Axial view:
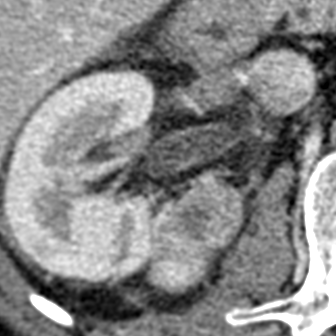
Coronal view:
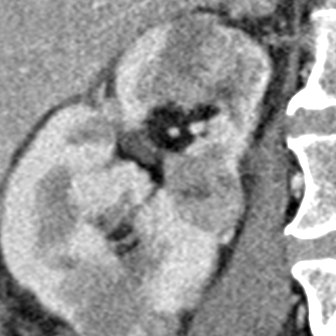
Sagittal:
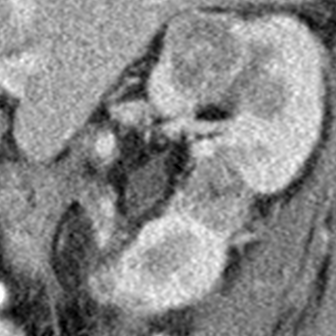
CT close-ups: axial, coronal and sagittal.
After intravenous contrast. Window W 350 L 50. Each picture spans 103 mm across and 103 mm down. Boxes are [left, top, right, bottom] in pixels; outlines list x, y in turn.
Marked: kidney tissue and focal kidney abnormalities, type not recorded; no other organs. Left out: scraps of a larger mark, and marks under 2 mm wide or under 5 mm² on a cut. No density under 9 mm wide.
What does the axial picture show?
Right kidney tissue: outline [103, 71, 138, 71, 142, 73, 152, 84, 153, 105, 147, 113, 146, 125, 133, 145, 123, 147, 100, 145, 94, 151, 86, 155, 80, 155, 74, 163, 74, 183, 90, 195, 107, 203, 144, 202, 150, 205, 159, 216, 165, 213, 166, 231, 176, 241, 193, 247, 218, 247, 219, 254, 203, 268, 199, 274, 199, 278, 188, 287, 166, 287, 162, 285, 153, 278, 152, 267, 144, 267, 140, 270, 141, 272, 126, 273, 126, 276, 115, 280, 101, 281, 82, 281, 70, 278, 64, 273, 50, 272, 45, 268, 41, 268, 44, 264, 43, 262, 39, 261, 39, 255, 44, 251, 42, 247, 38, 246, 34, 250, 35, 253, 30, 255, 16, 239, 10, 228, 5, 213, 7, 178, 11, 168, 11, 158, 15, 157, 15, 152, 18, 149, 22, 131, 26, 123, 60, 88, 81, 76]; the slice crosses its middle third.
[{"finding": "abnormality", "kidney": "right", "notes": "seen only at its margin on this cut", "location": "[32, 243, 46, 258]"},
{"finding": "abnormality", "kidney": "right", "site": "medial part", "size": "26 mm", "density": "mean about 65 HU, hypodense to the adjacent parenchyma (105 HU)", "location": "[164, 179, 245, 250]"}]
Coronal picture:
Right kidney tissue: outline [203, 18, 215, 18, 240, 30, 256, 46, 264, 51, 272, 66, 272, 76, 264, 91, 261, 118, 248, 139, 240, 157, 241, 183, 238, 185, 233, 184, 231, 179, 234, 175, 225, 169, 222, 162, 210, 157, 205, 150, 199, 150, 193, 155, 184, 153, 185, 147, 196, 142, 205, 134, 213, 111, 210, 105, 156, 108, 142, 120, 140, 128, 126, 134, 117, 143, 116, 151, 124, 159, 145, 169, 158, 192, 165, 193, 184, 210, 189, 218, 201, 227, 210, 230, 223, 226, 228, 226, 229, 229, 219, 243, 209, 251, 207, 272, 178, 317, 168, 313, 153, 312, 146, 307, 149, 296, 141, 291, 143, 286, 141, 281, 147, 275, 146, 274, 133, 273, 117, 268, 102, 268, 84, 271, 78, 277, 63, 284, 64, 288, 68, 292, 66, 296, 68, 300, 72, 304, 83, 305, 78, 313, 78, 317, 82, 326, 77, 328, 56, 313, 16, 278, 7, 263, 0, 244, 0, 212, 11, 178, 30, 144, 63, 106, 74, 102, 98, 100, 115, 93, 117, 89, 118, 69, 124, 56, 129, 48, 147, 30, 175, 20, 177, 25, 172, 34, 173, 40, 180, 45, 189, 45, 200, 41, 211, 33, 211, 29, 207, 25, 202, 24].
[{"finding": "abnormality", "kidney": "right", "notes": "cut off by the picture's edge", "location": "[60, 266, 178, 335]"},
{"finding": "abnormality", "kidney": "right", "site": "medial middle third", "size": "29 mm", "location": "[162, 147, 245, 232]"},
{"finding": "abnormality", "kidney": "right", "site": "upper third", "size": "13 mm", "location": "[168, 20, 215, 54]"}]
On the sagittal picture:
Right kidney tissue: in two parts, outline [178, 192, 182, 194, 185, 210, 213, 227, 232, 229, 239, 223, 246, 223, 247, 227, 220, 253, 219, 273, 197, 303, 178, 312, 168, 312, 151, 317, 140, 316, 126, 308, 119, 301, 108, 300, 102, 296, 98, 288, 99, 283, 106, 271, 137, 241, 149, 221, 161, 214, 173, 196] and outline [277, 13, 286, 14, 292, 21, 309, 30, 323, 50, 322, 110, 320, 122, 313, 135, 303, 170, 284, 186, 257, 197, 248, 193, 245, 190, 245, 186, 228, 172, 231, 166, 229, 160, 231, 158, 243, 157, 251, 153, 247, 149, 232, 147, 217, 148, 211, 157, 203, 157, 198, 160, 193, 158, 195, 143, 200, 140, 214, 138, 225, 124, 231, 108, 228, 105, 199, 107, 194, 111, 195, 116, 192, 120, 184, 122, 174, 121, 153, 105, 150, 81, 154, 67, 163, 58, 164, 37, 168, 29, 182, 23, 184, 25, 182, 31, 184, 38, 182, 41, 212, 41, 226, 32, 224, 26, 216, 24, 217, 18, 261, 18].
[{"finding": "abnormality", "kidney": "right", "size": "18 mm", "location": "[142, 233, 193, 288]"},
{"finding": "abnormality", "kidney": "right", "size": "9 mm", "location": "[171, 55, 205, 80]"},
{"finding": "abnormality", "kidney": "right", "notes": "seen only at its margin on this cut", "location": "[178, 19, 229, 45]"},
{"finding": "abnormality", "kidney": "right", "site": "middle third", "size": "27 mm", "location": "[179, 145, 256, 232]"}]
The abnormality at [164, 179, 245, 250] (axial), [162, 147, 245, 232] (coronal) and [179, 145, 256, 232] (sagittal) is one and the same: right kidney, medial middle third, 24 mm wide, 22 mm deep and 26 mm tall on these cuts.